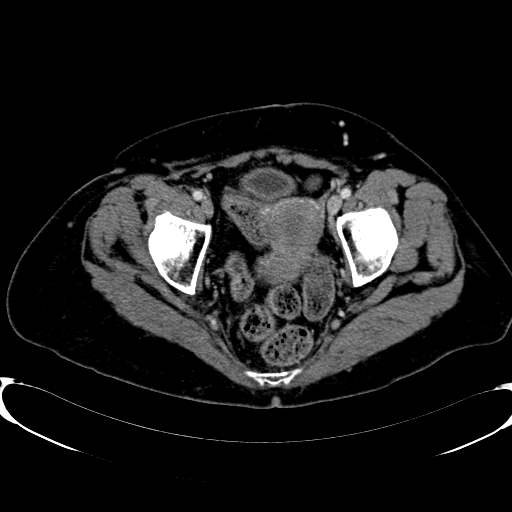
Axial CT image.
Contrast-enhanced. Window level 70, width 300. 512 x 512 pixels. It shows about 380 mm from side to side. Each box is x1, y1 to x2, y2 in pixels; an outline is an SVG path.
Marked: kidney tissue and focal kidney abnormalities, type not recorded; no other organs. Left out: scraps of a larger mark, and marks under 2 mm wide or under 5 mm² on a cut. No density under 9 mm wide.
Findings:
This slice is roughly 14 cm below the level of the kidneys and shows no kidney.